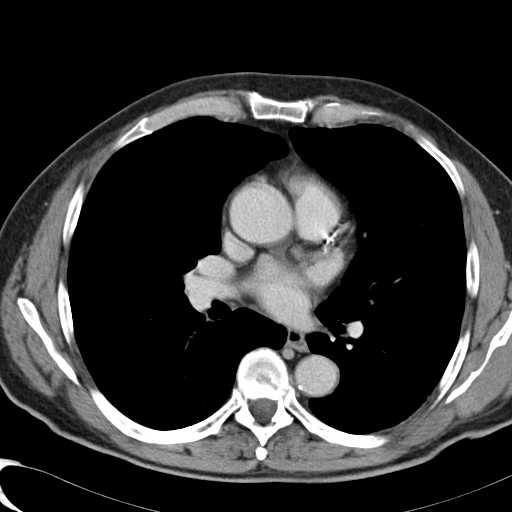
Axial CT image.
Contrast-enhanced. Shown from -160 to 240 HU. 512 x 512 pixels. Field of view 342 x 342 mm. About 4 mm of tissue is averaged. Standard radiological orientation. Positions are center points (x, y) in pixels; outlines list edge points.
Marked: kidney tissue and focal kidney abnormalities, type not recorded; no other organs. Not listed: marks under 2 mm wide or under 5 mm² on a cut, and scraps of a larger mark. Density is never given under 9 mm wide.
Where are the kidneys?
The slice lies above the level of the kidneys, by about 13 cm; no kidney tissue is cut.
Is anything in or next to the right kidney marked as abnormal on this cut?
No.
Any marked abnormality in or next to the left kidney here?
No.